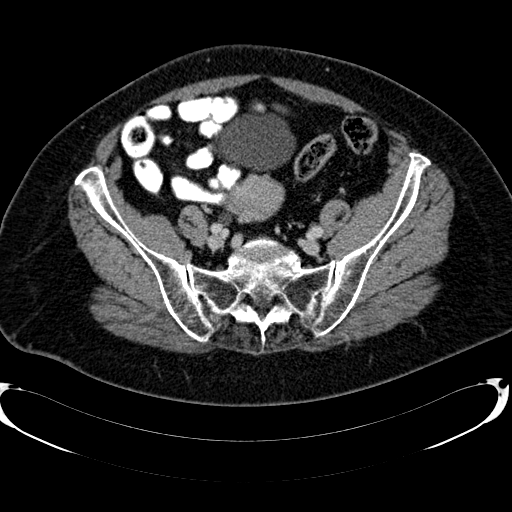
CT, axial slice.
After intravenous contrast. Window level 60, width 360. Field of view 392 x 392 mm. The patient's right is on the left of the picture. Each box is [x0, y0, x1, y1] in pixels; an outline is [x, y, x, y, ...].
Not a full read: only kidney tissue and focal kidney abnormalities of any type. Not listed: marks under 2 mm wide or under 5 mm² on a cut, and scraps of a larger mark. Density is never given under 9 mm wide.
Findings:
The slice lies below the level of the kidneys, by about 8 cm; no kidney tissue is cut.